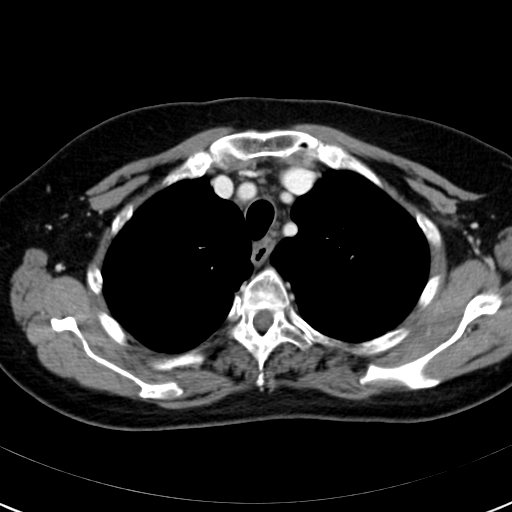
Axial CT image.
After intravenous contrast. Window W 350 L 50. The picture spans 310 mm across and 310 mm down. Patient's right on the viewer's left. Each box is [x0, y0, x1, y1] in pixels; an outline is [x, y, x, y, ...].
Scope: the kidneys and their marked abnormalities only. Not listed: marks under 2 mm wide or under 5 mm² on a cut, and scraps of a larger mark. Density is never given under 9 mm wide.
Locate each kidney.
No kidney is on this slice, which lies about 20 cm above the level of the kidneys.
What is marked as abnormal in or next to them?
None.